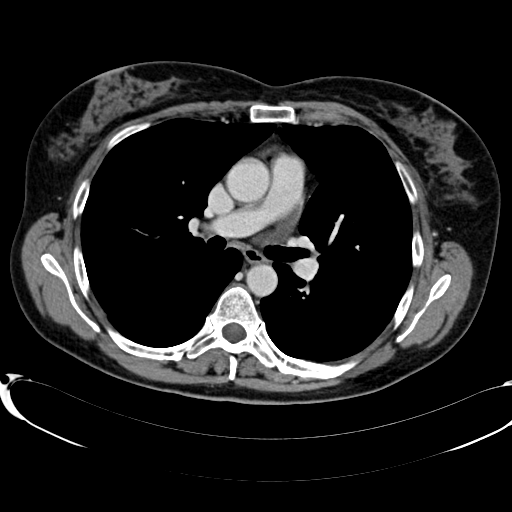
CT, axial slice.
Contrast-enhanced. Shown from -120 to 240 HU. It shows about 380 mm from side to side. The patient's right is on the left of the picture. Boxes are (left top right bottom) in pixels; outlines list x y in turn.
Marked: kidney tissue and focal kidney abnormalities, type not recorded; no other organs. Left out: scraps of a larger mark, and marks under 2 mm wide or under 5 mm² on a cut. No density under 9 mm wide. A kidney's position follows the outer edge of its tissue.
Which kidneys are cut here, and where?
The slice lies above the level of the kidneys, by about 17 cm; no kidney tissue is cut.
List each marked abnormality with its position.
None.